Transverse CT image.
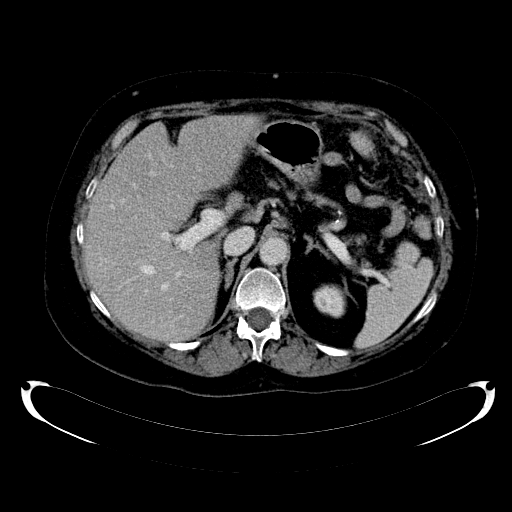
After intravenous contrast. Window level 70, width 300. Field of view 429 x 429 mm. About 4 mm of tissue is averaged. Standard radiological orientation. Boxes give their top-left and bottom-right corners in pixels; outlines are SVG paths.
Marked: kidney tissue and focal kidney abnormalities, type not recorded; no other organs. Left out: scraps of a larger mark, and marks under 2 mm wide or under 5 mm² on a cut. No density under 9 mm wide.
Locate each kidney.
The right kidney is not seen on this cut. The left renal parenchyma is at x1=312 y1=283 x2=347 y2=319, cut through its upper pole.
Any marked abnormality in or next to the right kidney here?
No.
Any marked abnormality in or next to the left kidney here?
No. The left kidney shows no marked abnormality here.